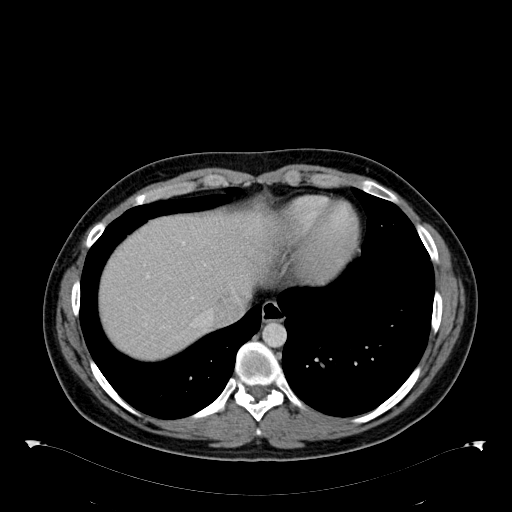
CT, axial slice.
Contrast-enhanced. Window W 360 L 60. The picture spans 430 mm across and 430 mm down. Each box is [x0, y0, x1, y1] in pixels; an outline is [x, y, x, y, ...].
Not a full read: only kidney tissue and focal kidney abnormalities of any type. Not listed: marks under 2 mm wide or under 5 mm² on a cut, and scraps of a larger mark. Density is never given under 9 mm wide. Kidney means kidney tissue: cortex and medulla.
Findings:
No kidney is on this slice, which lies about 6 cm above the level of the kidneys.